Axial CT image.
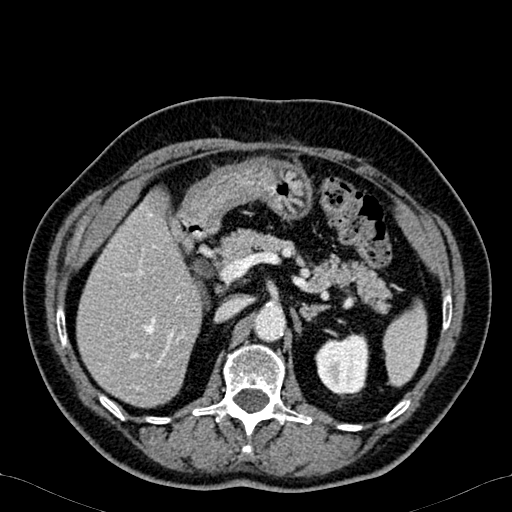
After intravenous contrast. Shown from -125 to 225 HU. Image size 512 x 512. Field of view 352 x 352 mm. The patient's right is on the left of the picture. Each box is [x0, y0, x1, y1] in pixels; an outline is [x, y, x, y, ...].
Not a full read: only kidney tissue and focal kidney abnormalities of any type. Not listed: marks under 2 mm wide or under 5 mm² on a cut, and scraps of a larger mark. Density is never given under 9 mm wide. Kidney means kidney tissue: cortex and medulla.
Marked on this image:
No right kidney on this image. Left kidney [314, 333, 371, 396], cut through its upper third.